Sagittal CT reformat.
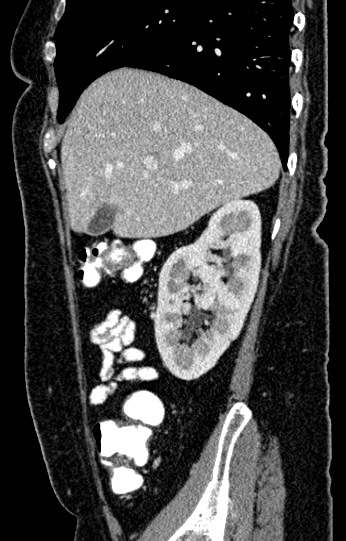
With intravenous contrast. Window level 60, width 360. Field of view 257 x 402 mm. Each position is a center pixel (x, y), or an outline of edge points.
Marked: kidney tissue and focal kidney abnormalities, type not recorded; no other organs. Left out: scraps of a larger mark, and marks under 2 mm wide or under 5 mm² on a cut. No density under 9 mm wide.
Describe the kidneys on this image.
Right kidney tissue: outline (238, 200) (250, 200) (255, 203) (258, 206) (262, 219) (261, 268) (259, 274) (258, 288) (253, 298) (252, 305) (249, 309) (248, 315) (239, 337) (231, 344) (228, 350) (219, 359) (211, 370) (197, 380) (185, 381) (174, 377) (169, 373) (163, 364) (156, 346) (154, 321) (158, 300) (157, 289) (160, 271) (166, 260) (175, 250) (179, 247) (194, 244) (196, 242) (202, 230) (208, 226) (207, 221) (220, 207) (226, 203).
No abnormality is recorded in the right kidney on this cut.